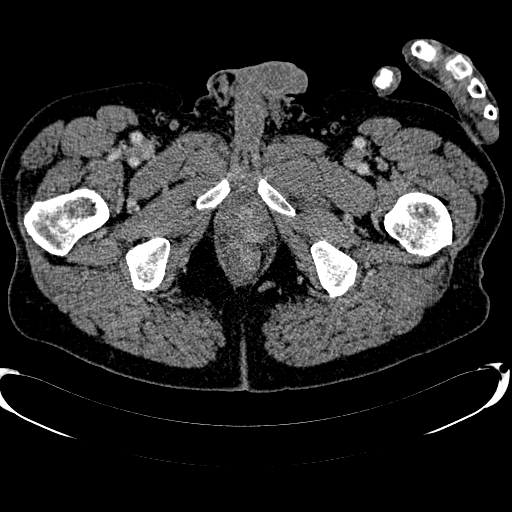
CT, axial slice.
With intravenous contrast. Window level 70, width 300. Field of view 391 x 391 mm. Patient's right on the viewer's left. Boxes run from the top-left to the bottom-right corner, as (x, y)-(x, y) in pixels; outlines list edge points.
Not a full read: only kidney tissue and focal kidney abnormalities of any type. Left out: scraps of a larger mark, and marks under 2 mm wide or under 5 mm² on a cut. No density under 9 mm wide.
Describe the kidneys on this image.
The slice lies below the level of the kidneys, by roughly 21 cm; no kidney tissue is cut.